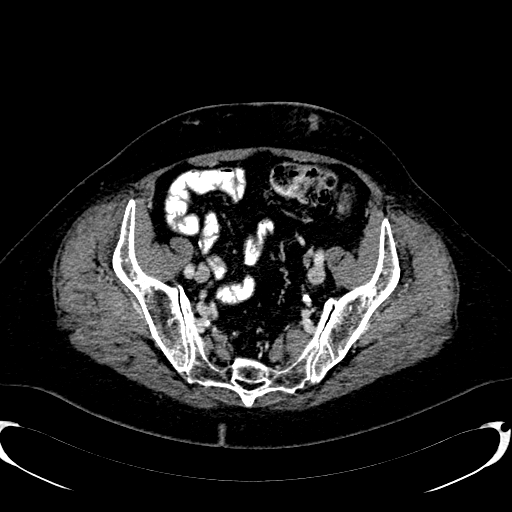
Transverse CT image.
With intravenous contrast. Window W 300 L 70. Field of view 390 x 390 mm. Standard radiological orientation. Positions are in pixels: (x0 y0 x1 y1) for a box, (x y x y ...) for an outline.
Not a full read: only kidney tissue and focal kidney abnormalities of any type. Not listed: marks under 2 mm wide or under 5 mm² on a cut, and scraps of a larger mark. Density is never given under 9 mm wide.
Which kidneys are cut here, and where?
No kidney is on this slice, which lies about 10 cm below the level of the kidney.
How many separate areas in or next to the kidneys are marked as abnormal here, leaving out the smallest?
None.